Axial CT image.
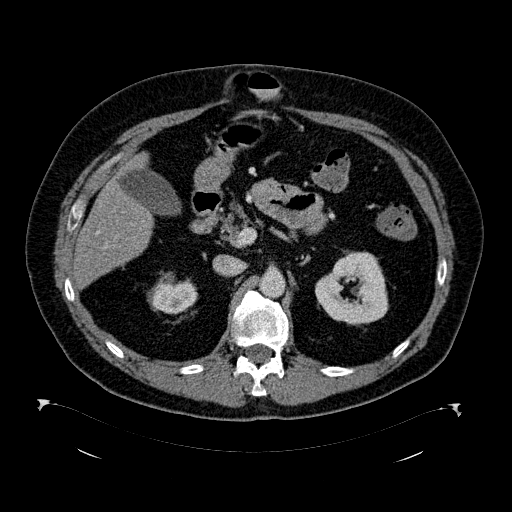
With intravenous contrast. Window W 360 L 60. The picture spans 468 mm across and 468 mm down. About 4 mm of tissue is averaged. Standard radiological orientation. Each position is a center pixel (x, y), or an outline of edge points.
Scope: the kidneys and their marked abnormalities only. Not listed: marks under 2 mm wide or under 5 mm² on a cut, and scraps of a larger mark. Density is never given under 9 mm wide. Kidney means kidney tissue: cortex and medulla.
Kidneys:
Right kidney tissue: outline (168, 279) (172, 281) (186, 282) (191, 284) (197, 293) (196, 302) (192, 306) (186, 308) (182, 312) (177, 314) (165, 313) (165, 311) (161, 311) (154, 307) (152, 305) (152, 294) (156, 287) (161, 282); the slice crosses its upper pole. Left kidney tissue: outline (360, 251) (373, 254) (377, 259) (386, 285) (389, 307) (386, 315) (374, 322) (349, 324) (345, 321) (338, 321) (332, 318) (326, 312) (318, 300) (315, 286) (321, 278) (331, 273) (338, 260) (349, 254).
No lesion is recorded in either kidney on this cut.